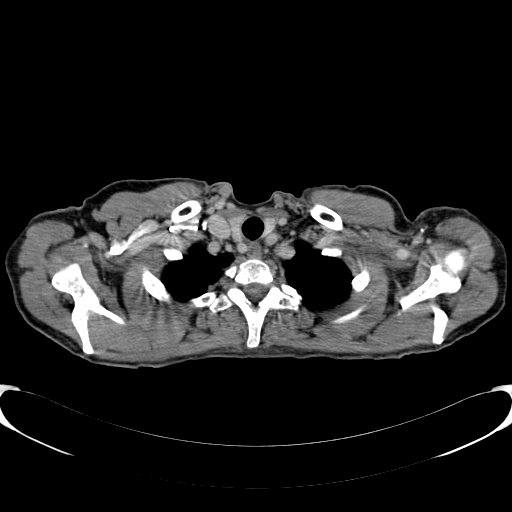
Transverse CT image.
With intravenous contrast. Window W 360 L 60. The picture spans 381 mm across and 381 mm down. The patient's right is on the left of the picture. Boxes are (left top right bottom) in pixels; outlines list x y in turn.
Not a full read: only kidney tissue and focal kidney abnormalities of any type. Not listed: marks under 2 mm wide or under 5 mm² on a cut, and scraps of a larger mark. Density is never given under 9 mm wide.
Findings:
This slice is about 23 cm above the level of the kidneys and shows no kidney.